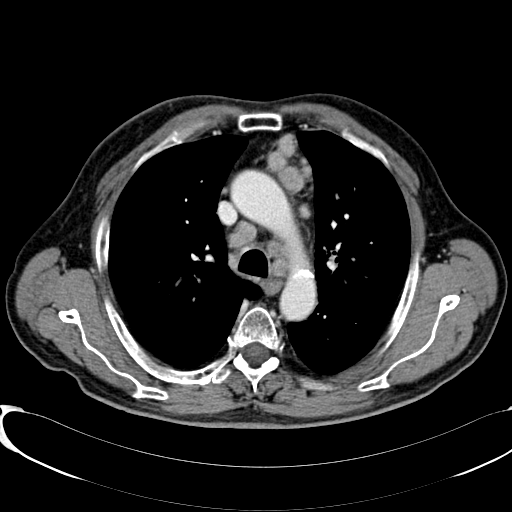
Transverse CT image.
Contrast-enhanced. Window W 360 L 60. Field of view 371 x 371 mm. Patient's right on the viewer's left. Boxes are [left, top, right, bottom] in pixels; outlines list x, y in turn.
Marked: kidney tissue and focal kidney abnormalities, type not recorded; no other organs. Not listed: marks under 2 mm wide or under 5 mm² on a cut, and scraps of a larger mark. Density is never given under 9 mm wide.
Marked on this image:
The slice lies above the level of the kidneys, by about 17 cm; no kidney tissue is cut.